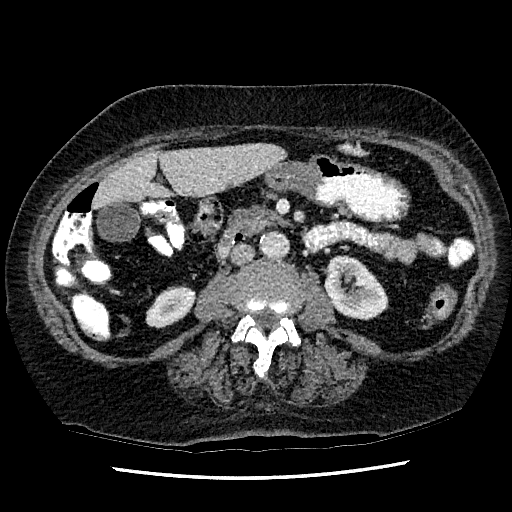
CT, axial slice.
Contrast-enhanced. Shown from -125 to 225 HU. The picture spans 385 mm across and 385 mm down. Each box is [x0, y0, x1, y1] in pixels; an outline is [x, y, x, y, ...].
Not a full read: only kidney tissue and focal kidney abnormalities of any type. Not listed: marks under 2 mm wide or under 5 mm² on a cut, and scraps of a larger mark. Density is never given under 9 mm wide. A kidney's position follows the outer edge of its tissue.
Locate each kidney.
Right kidney tissue: [144, 285, 197, 329], at the level of its lower pole. Left kidney tissue: [323, 254, 390, 321].
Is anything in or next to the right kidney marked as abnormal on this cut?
No. No focal abnormality is marked in the right kidney on this image.
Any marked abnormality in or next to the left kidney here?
No. No focal abnormality is recorded in the left kidney on this cut.